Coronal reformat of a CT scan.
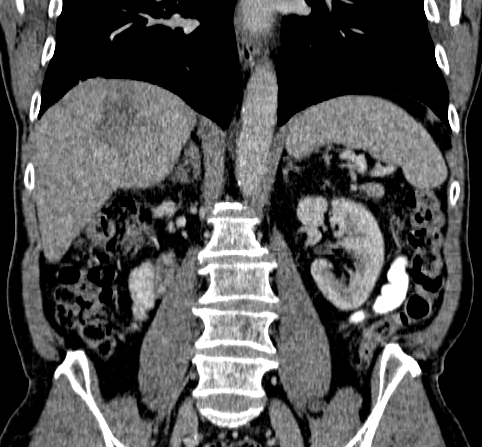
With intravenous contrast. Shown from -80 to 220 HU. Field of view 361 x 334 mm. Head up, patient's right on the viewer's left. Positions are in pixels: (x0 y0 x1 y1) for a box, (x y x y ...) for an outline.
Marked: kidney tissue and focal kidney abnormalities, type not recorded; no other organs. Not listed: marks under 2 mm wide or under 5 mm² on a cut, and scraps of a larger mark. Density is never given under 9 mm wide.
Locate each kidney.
No right kidney on this image. Left kidney tissue: in two parts, outline (303 199 327 199 327 207 325 214 323 216 323 217 325 219 324 221 324 226 318 227 316 229 310 229 308 227 304 226 301 223 300 220 296 216 299 211 300 203) and outline (330 199 355 199 365 205 371 211 376 219 384 239 383 263 381 273 370 294 369 299 354 311 344 311 328 301 323 295 314 276 311 273 311 265 314 262 314 259 325 259 328 263 332 263 334 274 341 281 347 285 349 283 350 277 348 271 355 267 355 260 347 251 346 246 343 243 345 236 341 234 341 228 332 215).
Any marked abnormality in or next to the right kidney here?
No.
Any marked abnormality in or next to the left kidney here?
No. No abnormality is recorded in the left kidney on this cut.